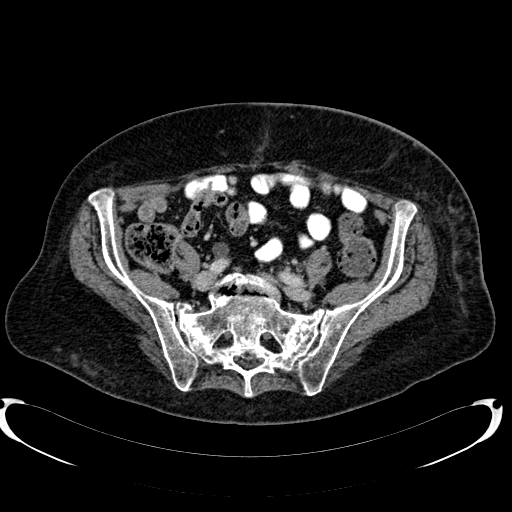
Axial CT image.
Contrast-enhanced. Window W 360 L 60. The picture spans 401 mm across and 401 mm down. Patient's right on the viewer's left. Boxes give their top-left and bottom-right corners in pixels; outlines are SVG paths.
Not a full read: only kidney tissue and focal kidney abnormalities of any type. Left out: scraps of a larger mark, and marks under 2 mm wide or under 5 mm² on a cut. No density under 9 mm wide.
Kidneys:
The slice lies below the level of the kidneys, by roughly 5 cm; no kidney tissue is cut.